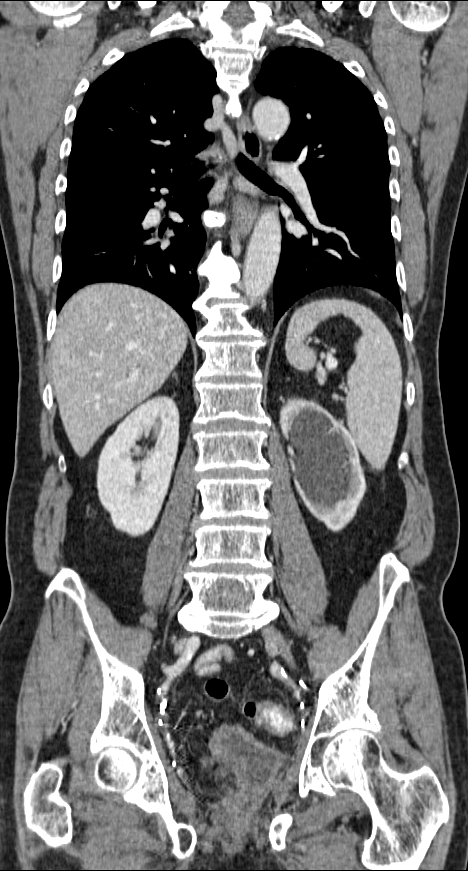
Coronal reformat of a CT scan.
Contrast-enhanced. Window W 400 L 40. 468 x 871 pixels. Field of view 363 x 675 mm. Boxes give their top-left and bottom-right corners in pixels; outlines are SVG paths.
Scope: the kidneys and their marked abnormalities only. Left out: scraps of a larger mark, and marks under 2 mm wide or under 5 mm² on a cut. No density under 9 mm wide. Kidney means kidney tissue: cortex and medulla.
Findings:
The right renal parenchyma is at x1=95 y1=394 x2=181 y2=536. Left kidney x1=279 y1=398 x2=368 y2=534.
No lesion is recorded in either kidney on this cut.